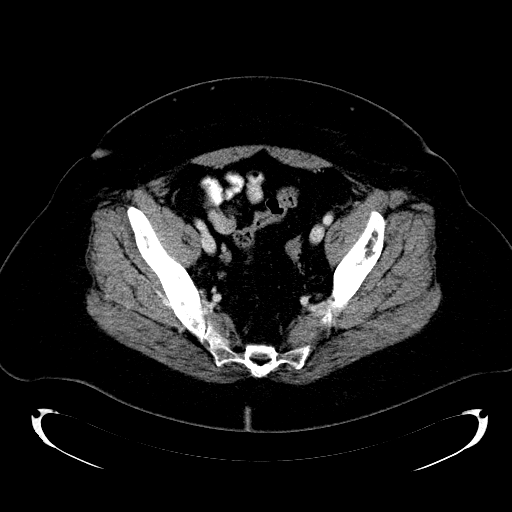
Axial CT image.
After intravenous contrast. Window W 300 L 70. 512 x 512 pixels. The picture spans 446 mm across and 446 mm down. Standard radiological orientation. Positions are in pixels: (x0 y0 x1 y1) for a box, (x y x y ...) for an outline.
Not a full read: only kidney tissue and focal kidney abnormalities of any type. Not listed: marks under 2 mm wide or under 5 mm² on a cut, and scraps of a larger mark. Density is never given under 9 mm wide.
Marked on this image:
This slice is roughly 10 cm below the level of the kidneys and shows no kidney.